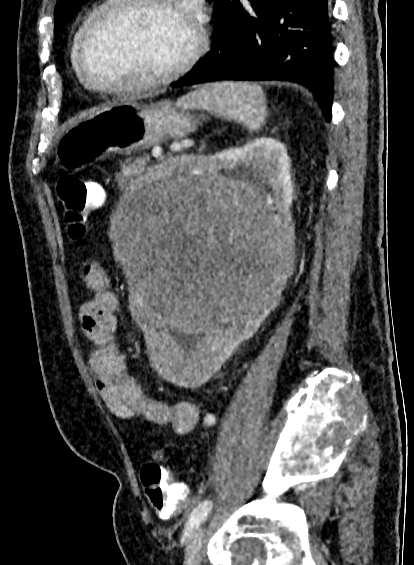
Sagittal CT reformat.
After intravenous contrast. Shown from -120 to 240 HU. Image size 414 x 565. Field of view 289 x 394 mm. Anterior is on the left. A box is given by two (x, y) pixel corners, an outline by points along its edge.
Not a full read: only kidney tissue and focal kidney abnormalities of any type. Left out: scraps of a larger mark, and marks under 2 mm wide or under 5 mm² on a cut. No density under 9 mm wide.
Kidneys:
Left kidney tissue: outline (260, 136) (271, 136) (274, 139) (281, 141) (288, 151) (291, 160) (291, 177) (294, 181) (294, 200) (292, 203) (291, 219) (285, 214) (278, 213) (268, 208) (268, 204) (263, 197) (259, 194) (254, 193) (257, 189) (253, 186) (249, 186) (241, 181) (233, 181) (231, 179) (223, 179) (220, 177) (217, 173) (218, 171) (216, 169) (214, 161) (208, 156) (224, 149) (240, 147) (250, 140) (257, 139).
164 mm focal lesion of the left kidney, outline (184, 154) (197, 154) (212, 158) (215, 161) (216, 168) (220, 176) (225, 179) (243, 181) (251, 186) (258, 188) (255, 192) (257, 194) (263, 195) (263, 197) (266, 199) (268, 203) (267, 206) (269, 208) (278, 211) (279, 213) (285, 213) (293, 220) (292, 264) (288, 276) (280, 292) (278, 305) (272, 310) (268, 318) (261, 326) (243, 341) (229, 360) (213, 376) (200, 386) (193, 389) (185, 389) (174, 382) (168, 381) (153, 365) (149, 351) (149, 345) (142, 330) (129, 312) (128, 285) (124, 278) (124, 275) (121, 272) (121, 268) (117, 265) (113, 257) (113, 240) (108, 235) (113, 224) (114, 209) (117, 202) (121, 200) (123, 185) (130, 184) (134, 180) (138, 180) (141, 174) (156, 165) (161, 158) (172, 158); about 55 HU inside.